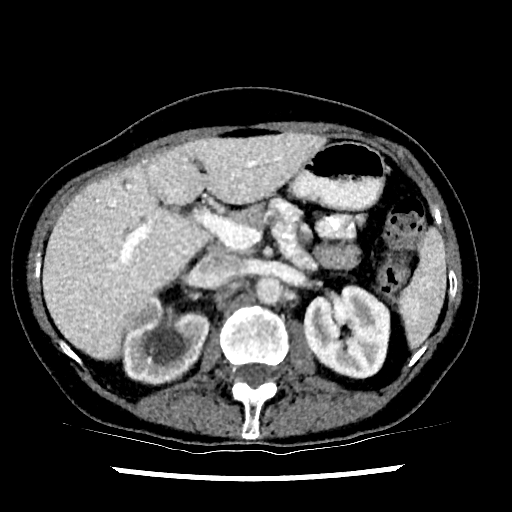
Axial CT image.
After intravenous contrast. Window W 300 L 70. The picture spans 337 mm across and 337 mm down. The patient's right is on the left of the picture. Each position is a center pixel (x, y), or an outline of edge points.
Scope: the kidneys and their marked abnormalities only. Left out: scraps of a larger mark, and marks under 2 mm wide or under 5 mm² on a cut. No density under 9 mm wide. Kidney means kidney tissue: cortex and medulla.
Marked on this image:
Right kidney tissue: outline (146, 298) (160, 299) (161, 306) (163, 307) (163, 316) (161, 317) (160, 324) (155, 330) (151, 331) (149, 336) (147, 337) (147, 348) (149, 352) (153, 355) (153, 358) (156, 360) (174, 360) (181, 355) (181, 352) (183, 351) (183, 339) (176, 328) (178, 327) (178, 322) (180, 322) (184, 318) (184, 316) (202, 316) (207, 319) (208, 323) (210, 324) (207, 340) (204, 342) (204, 348) (202, 349) (201, 356) (199, 357) (199, 359) (181, 377) (177, 378) (176, 380) (170, 381) (166, 384) (147, 384) (143, 381) (137, 381) (133, 378) (129, 378) (125, 371) (125, 363) (123, 362) (123, 348) (125, 347) (126, 334) (128, 333) (129, 327) (131, 326) (132, 318) (135, 315) (135, 311) (137, 310) (138, 304) (140, 303) (140, 301). Left kidney tissue: outline (348, 286) (360, 287) (361, 289) (371, 293) (379, 301) (383, 302) (386, 305) (390, 313) (390, 336) (389, 345) (387, 346) (386, 360) (384, 361) (380, 371) (377, 374) (373, 375) (372, 377) (368, 378) (348, 377) (347, 375) (339, 374) (338, 372) (331, 369) (329, 366) (324, 365) (321, 362) (321, 360) (316, 356) (316, 353) (311, 349) (310, 344) (308, 343) (307, 335) (305, 334) (304, 322) (305, 316) (307, 315) (308, 307) (314, 299) (325, 298) (330, 302) (331, 307) (333, 308) (335, 320) (339, 326) (339, 340) (343, 342) (344, 345) (348, 345) (349, 337) (354, 334) (352, 333) (352, 327) (354, 326) (354, 325) (350, 321) (348, 321) (345, 314) (345, 307) (342, 304) (343, 289); the slice crosses its interpolar region.
No focal abnormality is marked in either kidney on this image.